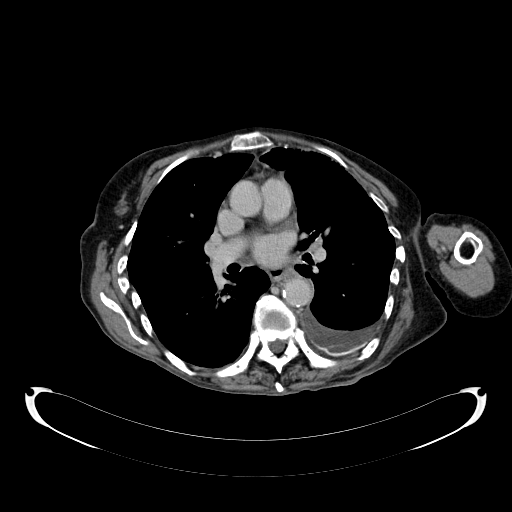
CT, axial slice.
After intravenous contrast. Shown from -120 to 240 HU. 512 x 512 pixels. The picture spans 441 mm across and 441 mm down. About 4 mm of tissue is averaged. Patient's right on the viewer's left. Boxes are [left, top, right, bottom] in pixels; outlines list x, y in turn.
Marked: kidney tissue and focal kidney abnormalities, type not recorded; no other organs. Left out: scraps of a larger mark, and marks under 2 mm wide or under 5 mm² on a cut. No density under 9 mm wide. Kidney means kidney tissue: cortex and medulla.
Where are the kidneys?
This slice is roughly 11 cm above the level of the kidneys and shows no kidney.
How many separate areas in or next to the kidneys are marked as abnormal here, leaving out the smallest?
None.